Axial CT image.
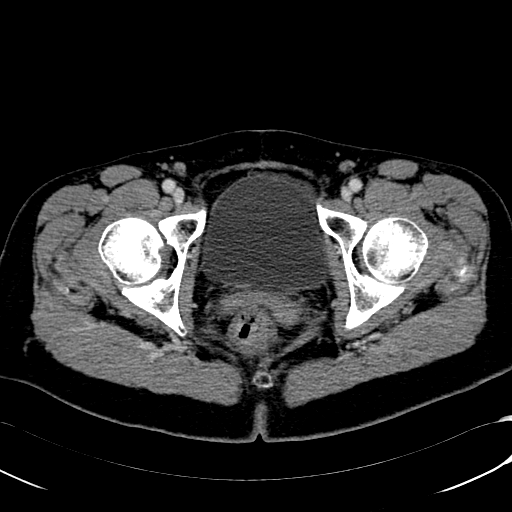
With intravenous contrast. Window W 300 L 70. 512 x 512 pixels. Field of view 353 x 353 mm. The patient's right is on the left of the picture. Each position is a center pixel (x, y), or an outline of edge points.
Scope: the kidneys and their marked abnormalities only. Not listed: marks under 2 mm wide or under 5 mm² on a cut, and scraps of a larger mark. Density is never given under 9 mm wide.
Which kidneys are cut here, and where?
No kidney is on this slice, which lies roughly 17 cm below the level of the kidneys.
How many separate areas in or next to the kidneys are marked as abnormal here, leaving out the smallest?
None.